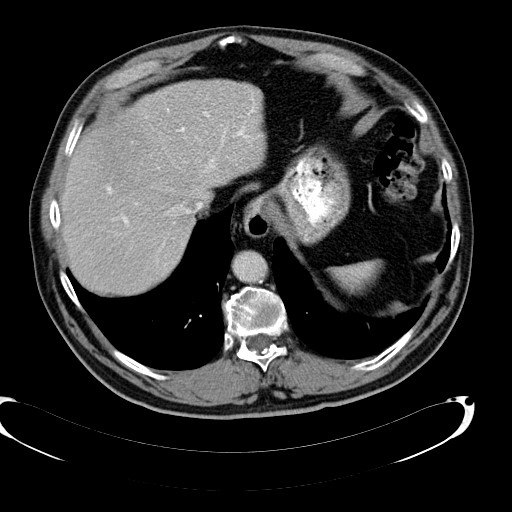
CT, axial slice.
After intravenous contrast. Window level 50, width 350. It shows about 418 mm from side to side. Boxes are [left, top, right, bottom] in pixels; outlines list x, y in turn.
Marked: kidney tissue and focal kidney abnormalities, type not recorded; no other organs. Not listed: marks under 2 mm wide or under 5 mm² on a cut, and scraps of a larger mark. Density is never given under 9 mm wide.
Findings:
The slice lies above the level of the kidneys, by roughly 5 cm; no kidney tissue is cut.